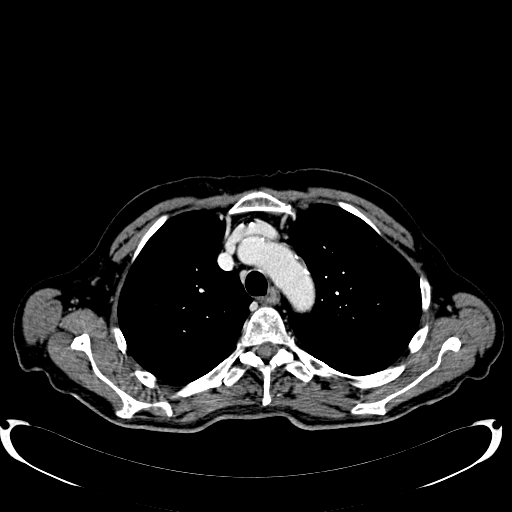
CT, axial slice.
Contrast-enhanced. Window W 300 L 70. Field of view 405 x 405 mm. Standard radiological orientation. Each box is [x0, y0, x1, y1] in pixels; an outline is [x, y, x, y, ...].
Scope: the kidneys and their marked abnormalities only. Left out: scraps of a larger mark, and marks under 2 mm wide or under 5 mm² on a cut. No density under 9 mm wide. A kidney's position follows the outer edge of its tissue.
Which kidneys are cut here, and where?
No kidney is on this slice, which lies about 23 cm above the level of the kidney.
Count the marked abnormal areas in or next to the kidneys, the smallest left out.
None.